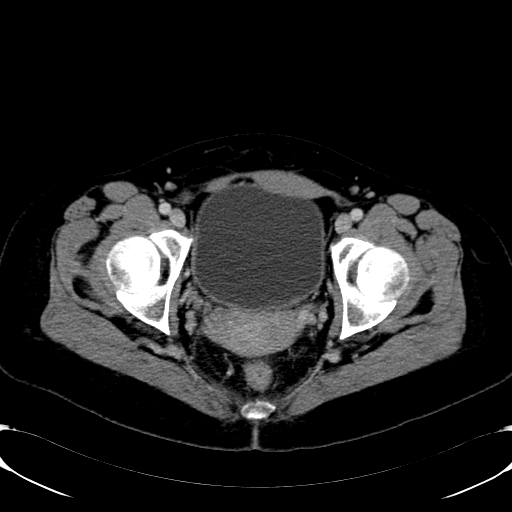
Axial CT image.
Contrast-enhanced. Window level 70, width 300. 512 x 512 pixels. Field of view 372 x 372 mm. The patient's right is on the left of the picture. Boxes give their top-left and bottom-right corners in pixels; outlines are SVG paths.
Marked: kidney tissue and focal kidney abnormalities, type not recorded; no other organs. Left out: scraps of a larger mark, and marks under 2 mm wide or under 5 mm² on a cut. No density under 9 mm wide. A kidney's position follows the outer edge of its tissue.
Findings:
The slice lies below the level of the kidneys, by about 14 cm; no kidney tissue is cut.